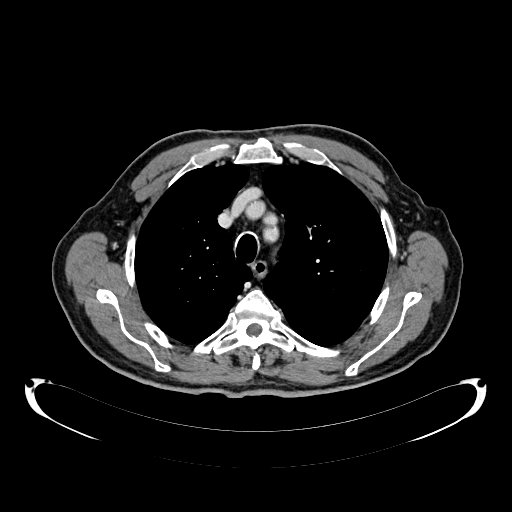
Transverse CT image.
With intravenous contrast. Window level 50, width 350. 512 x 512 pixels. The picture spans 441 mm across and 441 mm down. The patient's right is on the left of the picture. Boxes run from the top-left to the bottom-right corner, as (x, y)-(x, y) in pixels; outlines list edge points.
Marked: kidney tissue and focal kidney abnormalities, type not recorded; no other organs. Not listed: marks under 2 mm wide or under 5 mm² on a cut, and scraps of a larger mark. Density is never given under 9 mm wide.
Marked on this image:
The slice lies above the level of the kidneys, by roughly 21 cm; no kidney tissue is cut.